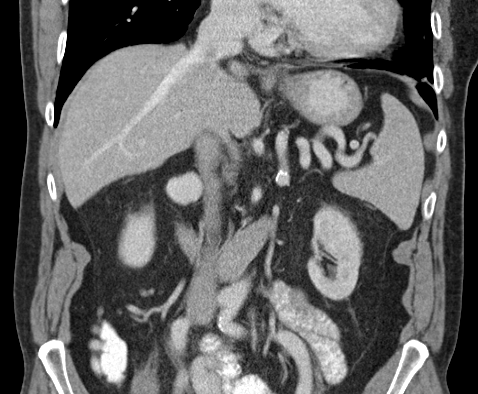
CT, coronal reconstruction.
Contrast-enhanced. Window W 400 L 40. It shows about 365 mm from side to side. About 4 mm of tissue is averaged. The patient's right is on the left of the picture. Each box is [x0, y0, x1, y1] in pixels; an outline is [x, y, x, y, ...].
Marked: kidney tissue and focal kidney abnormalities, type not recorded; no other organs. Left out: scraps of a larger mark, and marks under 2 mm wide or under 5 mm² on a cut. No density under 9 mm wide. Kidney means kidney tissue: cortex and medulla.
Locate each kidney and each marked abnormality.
Right kidney tissue: outline [141, 213, 151, 214, 152, 222, 154, 225, 154, 247, 150, 258, 144, 265, 141, 267, 132, 267, 127, 265, 121, 258, 120, 242, 124, 229, 130, 218, 135, 214]. Left kidney tissue: outline [324, 207, 334, 208, 345, 215, 354, 227, 362, 247, 362, 256, 358, 270, 357, 283, 350, 296, 343, 300, 332, 300, 325, 297, 313, 284, 308, 270, 310, 260, 314, 260, 321, 266, 324, 273, 328, 277, 331, 277, 335, 272, 335, 261, 328, 253, 325, 252, 317, 244, 314, 233, 315, 215, 320, 209].
No focal abnormality is marked in the right kidney on this image.